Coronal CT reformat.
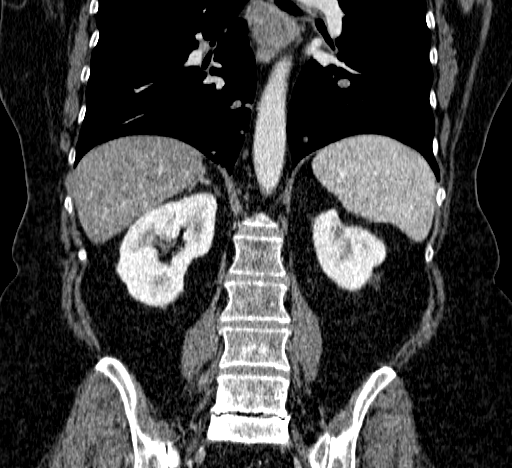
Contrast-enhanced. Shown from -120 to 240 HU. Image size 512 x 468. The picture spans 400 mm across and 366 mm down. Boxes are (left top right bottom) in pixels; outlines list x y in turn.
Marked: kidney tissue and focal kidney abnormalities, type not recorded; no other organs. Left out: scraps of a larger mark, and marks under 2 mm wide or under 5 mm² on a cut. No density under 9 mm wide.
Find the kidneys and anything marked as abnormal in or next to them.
Right kidney tissue: (115 192 219 309). Left kidney (312 207 387 292).
No focal abnormality is marked in either kidney on this image.